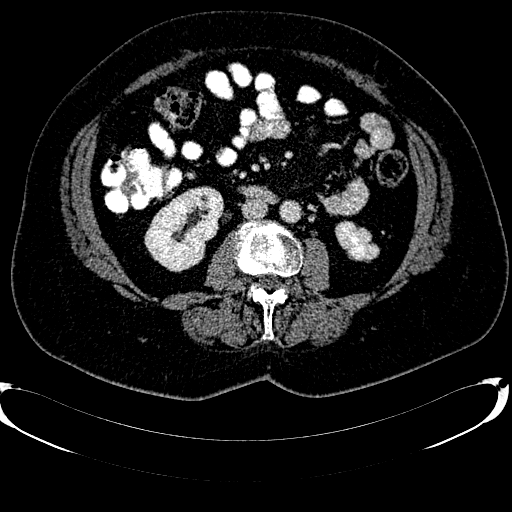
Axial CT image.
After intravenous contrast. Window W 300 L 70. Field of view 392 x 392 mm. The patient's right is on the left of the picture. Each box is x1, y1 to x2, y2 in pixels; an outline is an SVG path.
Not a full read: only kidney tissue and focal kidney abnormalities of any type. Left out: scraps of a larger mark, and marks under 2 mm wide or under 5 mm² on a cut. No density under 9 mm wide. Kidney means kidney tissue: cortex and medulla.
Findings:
Right kidney tissue: outline M201 187L213 189L218 192L223 199V211L221 217L218 219V231L214 236L205 241L203 259L200 262L183 271H174L161 264L154 258L146 246V233L147 230L148 231L153 224L154 216L155 217L171 201L182 195L184 192Z. Left kidney tissue: outline M342 223H352L358 229L364 228L369 231L371 235L370 242L379 247L378 255L370 260H357L352 258L341 245L338 239L337 228Z, at the level of its lower pole.
Focal lesion of the right kidney, at x1=200 y1=194 x2=209 y2=204; seen only at its margin on this cut.
No focal abnormality is marked in the left kidney on this image.